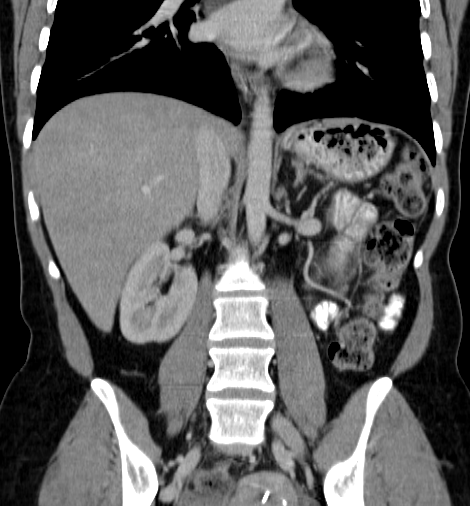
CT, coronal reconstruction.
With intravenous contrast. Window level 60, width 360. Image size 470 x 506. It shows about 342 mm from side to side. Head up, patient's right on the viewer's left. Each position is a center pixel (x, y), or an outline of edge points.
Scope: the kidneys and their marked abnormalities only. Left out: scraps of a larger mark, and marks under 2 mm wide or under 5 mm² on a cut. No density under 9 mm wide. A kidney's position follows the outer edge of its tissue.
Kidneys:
Right kidney tissue: outline (159, 239) (164, 239) (167, 241) (171, 255) (171, 268) (167, 272) (167, 276) (161, 277) (157, 280) (157, 281) (161, 284) (161, 292) (165, 295) (168, 295) (170, 293) (171, 283) (174, 281) (175, 269) (179, 269) (190, 264) (196, 270) (196, 276) (198, 281) (197, 298) (193, 305) (192, 311) (184, 321) (178, 334) (172, 340) (165, 343) (146, 343) (143, 345) (137, 345) (127, 341) (121, 334) (119, 324) (119, 309) (121, 305) (120, 294) (128, 273) (133, 264) (143, 252) (144, 248) (147, 245). No left kidney on this image.
The right kidney shows no marked focal lesion here.